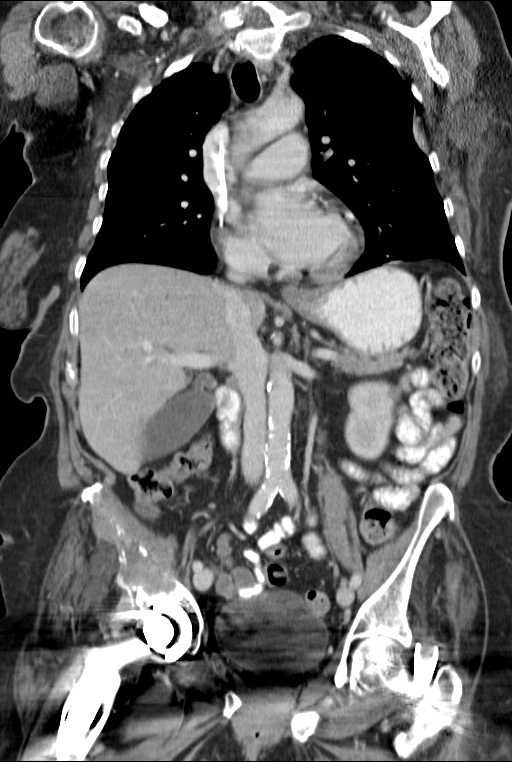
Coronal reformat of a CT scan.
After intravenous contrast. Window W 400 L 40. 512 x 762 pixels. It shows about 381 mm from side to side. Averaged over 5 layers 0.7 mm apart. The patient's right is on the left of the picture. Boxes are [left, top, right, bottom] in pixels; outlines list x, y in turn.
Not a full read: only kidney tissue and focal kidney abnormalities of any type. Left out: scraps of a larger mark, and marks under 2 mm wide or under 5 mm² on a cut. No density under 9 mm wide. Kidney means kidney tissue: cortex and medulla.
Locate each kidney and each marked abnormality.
The right kidney is not seen on this cut. The left renal parenchyma is at [344, 380, 396, 461].
| Finding and side | Description | Size on this cut | Attenuation | Position |
|---|---|---|---|---|
| focal abnormality, left kidney | lateral part | 10 by 10 mm | - | [386, 386, 402, 402] |